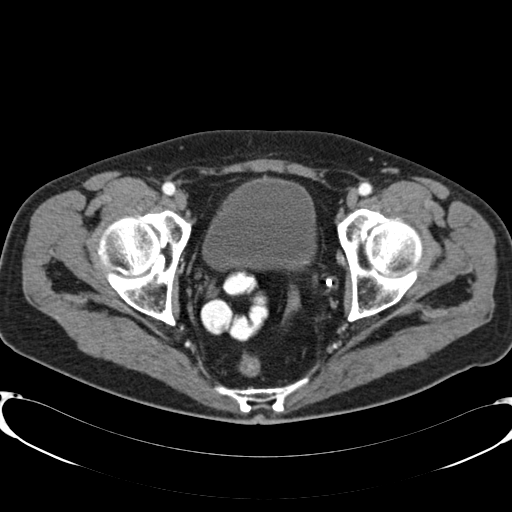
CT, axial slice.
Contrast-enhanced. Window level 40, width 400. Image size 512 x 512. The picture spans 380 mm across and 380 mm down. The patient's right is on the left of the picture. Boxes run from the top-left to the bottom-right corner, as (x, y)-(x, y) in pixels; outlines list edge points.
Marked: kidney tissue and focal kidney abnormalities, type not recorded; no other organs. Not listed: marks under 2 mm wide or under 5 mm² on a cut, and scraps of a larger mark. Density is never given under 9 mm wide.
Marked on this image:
The slice lies below the level of the kidneys, by about 18 cm; no kidney tissue is cut.